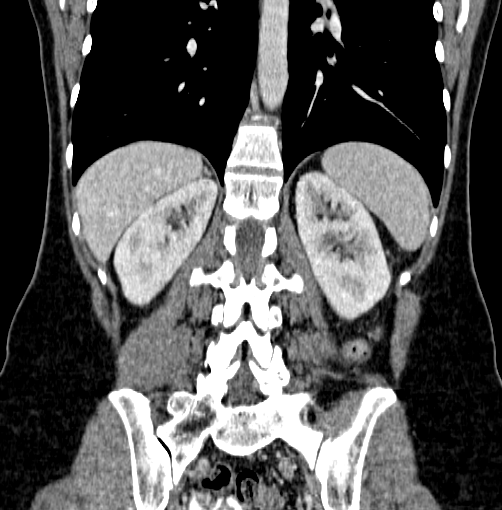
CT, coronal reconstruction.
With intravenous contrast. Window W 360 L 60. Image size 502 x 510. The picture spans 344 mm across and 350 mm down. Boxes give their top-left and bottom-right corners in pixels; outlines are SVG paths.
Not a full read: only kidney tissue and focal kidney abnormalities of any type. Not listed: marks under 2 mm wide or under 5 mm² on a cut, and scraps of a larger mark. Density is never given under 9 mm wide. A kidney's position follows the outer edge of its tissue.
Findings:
Right kidney tissue: outline M199 177H211L219 189L215 206L205 227L204 234L199 240L195 249L189 255L183 265L174 273L169 282L164 286L160 293L153 298L147 306H136L130 302L123 293L122 284L120 282L119 275L115 269V252L120 242V239L129 226L143 212H145L160 199H162L163 197L178 188H182L188 184L197 181Z. Left kidney tissue: outline M311 171H319L321 173H324L337 186L356 197L365 206L377 228L380 242L385 252V259L390 271L389 288L383 297L369 311H366L362 315H359L354 319H344L337 311L330 306L320 284L319 277L317 273L314 271L309 255L304 249L299 236L297 228V211L295 206L294 193L300 177L305 173H309Z.
Lesion of the left kidney, at x1=323 y1=231 x2=338 y2=246; seen only at its margin on this cut.
The right kidney shows no marked lesion here.